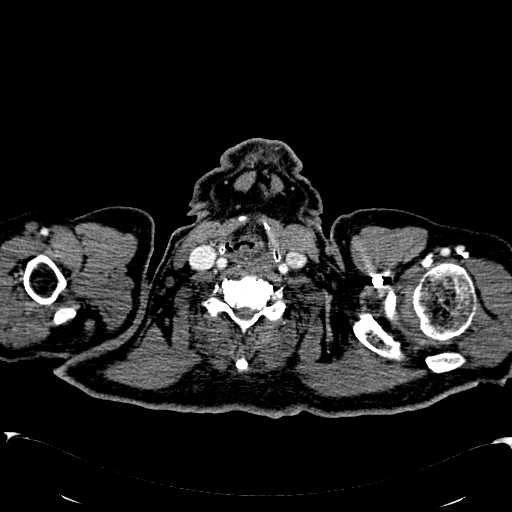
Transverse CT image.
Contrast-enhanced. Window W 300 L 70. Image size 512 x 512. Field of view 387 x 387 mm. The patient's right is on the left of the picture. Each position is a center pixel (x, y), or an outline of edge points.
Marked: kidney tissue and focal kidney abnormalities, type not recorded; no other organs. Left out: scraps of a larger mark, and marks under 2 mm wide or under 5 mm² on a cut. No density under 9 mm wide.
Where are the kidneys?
No kidney is on this slice, which lies about 29 cm above the level of the kidneys.
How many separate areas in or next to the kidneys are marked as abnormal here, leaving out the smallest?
None.